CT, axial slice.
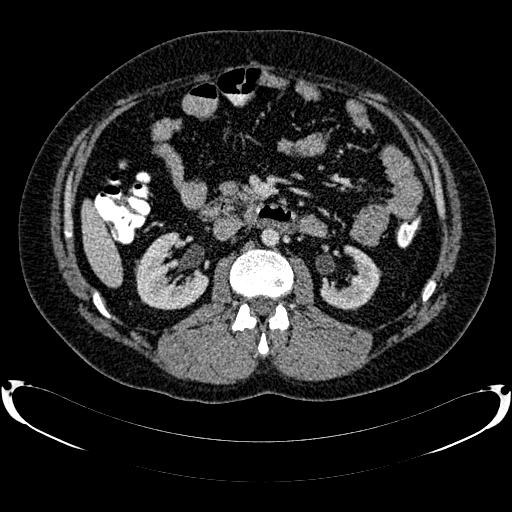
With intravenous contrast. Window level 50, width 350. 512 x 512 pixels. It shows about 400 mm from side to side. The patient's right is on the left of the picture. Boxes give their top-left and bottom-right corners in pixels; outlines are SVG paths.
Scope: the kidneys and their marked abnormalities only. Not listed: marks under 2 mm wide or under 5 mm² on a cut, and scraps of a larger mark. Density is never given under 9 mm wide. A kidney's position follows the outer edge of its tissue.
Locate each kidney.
Right kidney tissue: x1=135 y1=231 x2=209 y2=310, at the level of its mid portion. Left kidney tissue: x1=319 y1=243 x2=382 y2=310, at the level of its mid portion.
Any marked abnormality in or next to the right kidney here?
No. The right kidney shows no marked focal lesion here.
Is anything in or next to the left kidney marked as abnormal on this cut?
No. The left kidney shows no marked focal lesion here.